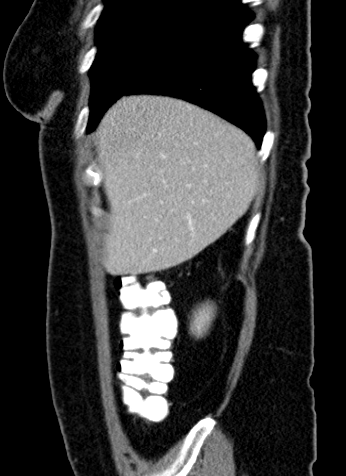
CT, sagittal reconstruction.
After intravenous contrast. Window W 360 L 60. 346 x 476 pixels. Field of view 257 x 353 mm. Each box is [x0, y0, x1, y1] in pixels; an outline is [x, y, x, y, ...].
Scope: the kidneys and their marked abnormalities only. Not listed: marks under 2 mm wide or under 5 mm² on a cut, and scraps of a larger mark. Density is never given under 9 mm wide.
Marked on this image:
Right kidney [188, 303, 214, 336].
No focal abnormality is marked in the right kidney on this image.